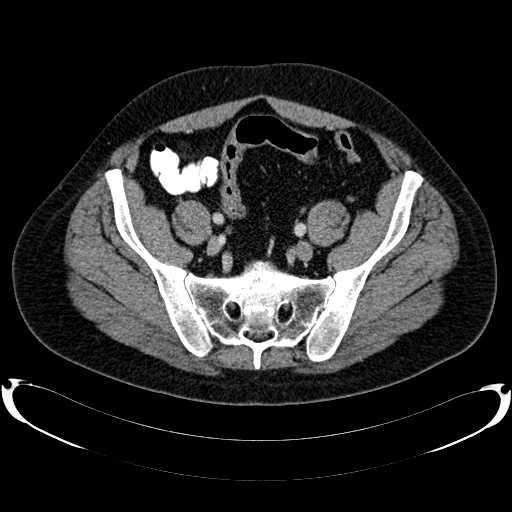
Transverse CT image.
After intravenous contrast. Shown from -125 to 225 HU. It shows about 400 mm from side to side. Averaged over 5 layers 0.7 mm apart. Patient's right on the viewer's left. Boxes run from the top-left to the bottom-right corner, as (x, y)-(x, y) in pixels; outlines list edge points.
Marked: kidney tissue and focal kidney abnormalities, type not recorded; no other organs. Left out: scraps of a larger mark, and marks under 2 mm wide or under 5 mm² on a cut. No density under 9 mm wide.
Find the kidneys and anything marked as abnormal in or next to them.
No kidney is on this slice, which lies about 11 cm below the level of the kidneys.